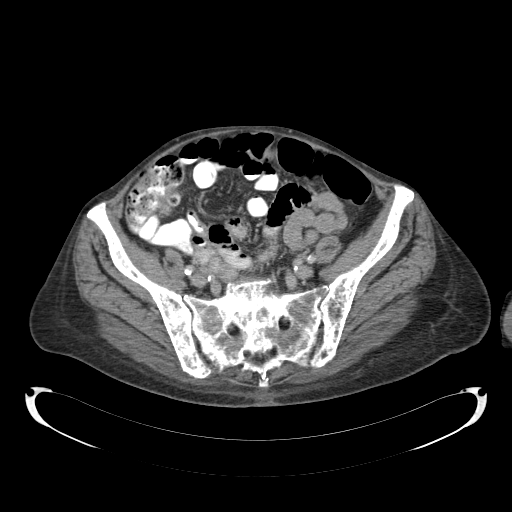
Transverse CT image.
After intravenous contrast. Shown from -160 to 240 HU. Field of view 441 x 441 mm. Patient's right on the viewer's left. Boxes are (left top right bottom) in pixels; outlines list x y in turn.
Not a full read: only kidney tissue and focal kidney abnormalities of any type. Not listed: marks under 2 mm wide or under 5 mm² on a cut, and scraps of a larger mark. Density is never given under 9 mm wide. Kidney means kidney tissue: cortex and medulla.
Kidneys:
No kidney is on this slice, which lies about 3 cm below the level of the kidneys.